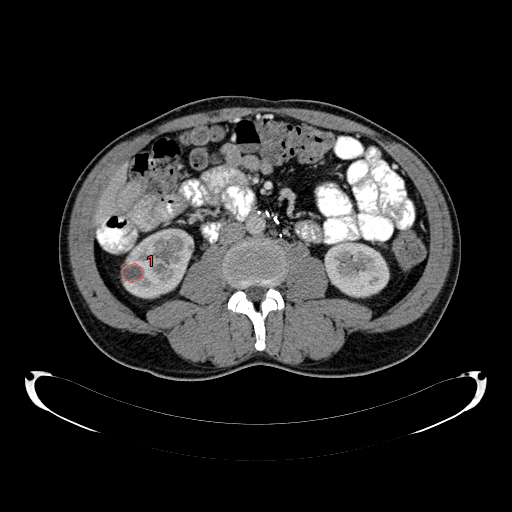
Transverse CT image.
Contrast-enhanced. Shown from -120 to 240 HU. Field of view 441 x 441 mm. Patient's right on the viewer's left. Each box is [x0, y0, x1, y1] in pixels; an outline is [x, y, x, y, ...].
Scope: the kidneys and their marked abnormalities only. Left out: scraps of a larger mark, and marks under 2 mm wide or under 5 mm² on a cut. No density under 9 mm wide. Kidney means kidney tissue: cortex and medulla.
Right kidney [119, 227, 196, 300], at the level of its lower pole. Left kidney tissue: [323, 241, 392, 299]; the slice crosses its lower pole.
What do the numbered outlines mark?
1. The right kidney has a lesion of 16 mm, lateral part, attenuation near 20 HU, darker than the nearby kidney tissue (about 120 HU).
Marked but not outlined on the picture:
The right kidney has a lesion of 6 mm, medial part, at [185, 245, 194, 253].